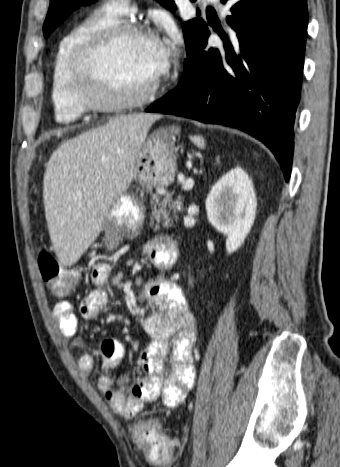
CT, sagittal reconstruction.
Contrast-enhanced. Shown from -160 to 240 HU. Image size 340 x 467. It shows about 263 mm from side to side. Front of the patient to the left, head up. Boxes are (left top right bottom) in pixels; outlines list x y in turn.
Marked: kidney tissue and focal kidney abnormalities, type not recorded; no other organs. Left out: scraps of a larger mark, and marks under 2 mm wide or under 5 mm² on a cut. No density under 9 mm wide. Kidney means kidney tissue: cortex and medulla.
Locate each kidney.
Left kidney (204 163 258 254).
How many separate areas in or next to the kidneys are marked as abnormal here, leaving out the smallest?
None.
No focal abnormality is marked in the left kidney on this image.